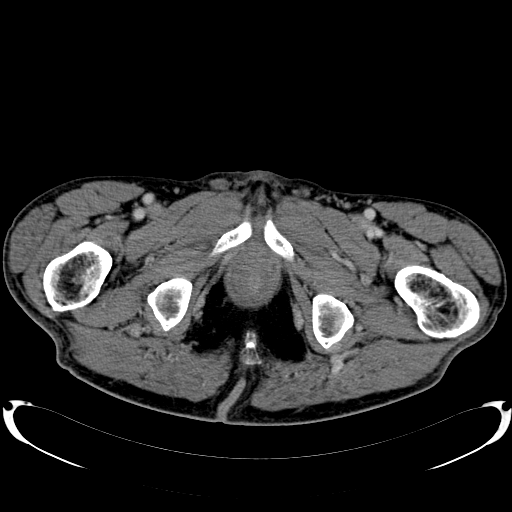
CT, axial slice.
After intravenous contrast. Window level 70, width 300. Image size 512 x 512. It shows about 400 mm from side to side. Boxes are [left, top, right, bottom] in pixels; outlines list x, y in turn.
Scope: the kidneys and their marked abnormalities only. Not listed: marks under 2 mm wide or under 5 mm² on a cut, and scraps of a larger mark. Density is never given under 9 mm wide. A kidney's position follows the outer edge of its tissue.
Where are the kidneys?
The slice lies below the level of the kidneys, by about 19 cm; no kidney tissue is cut.
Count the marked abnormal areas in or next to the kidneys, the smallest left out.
None.